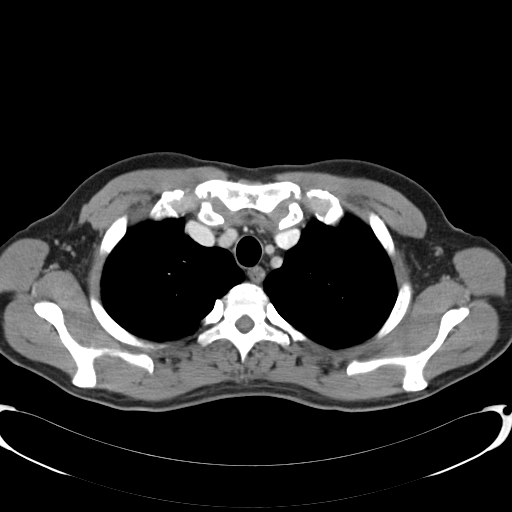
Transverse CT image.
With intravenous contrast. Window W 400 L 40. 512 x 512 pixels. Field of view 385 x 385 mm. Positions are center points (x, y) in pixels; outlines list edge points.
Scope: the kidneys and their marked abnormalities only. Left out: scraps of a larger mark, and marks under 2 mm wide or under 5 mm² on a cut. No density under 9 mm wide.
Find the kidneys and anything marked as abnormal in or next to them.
The slice lies above the level of the kidneys, by about 27 cm; no kidney tissue is cut.